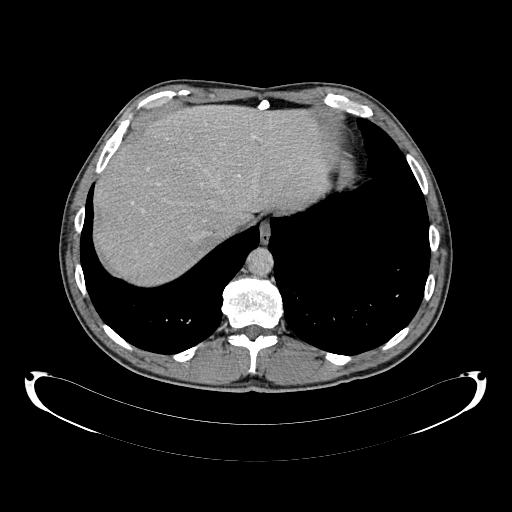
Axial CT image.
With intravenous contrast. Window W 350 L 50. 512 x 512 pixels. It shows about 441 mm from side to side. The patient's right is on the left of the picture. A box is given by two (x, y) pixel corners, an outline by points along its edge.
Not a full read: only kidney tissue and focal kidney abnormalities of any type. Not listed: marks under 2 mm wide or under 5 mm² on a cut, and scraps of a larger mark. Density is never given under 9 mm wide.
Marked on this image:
The slice lies above the level of the kidneys, by roughly 4 cm; no kidney tissue is cut.